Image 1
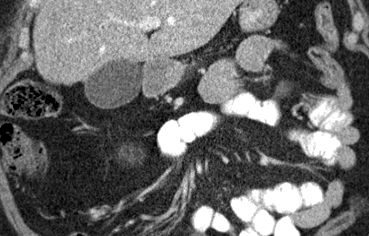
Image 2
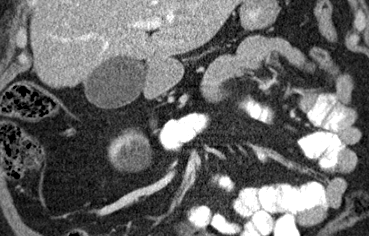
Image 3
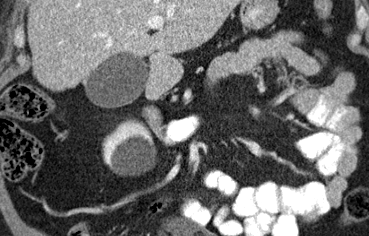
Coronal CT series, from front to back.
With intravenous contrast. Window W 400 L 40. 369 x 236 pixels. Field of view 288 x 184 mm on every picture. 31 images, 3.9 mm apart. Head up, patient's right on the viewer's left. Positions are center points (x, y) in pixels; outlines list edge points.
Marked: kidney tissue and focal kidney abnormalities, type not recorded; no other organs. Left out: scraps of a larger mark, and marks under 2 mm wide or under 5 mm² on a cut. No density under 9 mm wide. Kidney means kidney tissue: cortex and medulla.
The right kidney comes into view on image 2. On image 2, right kidney outline (133, 132) (143, 136) (146, 139) (147, 144) (146, 145) (138, 142) (134, 142) (125, 145) (118, 152) (117, 157) (113, 161) (110, 154) (110, 150) (115, 140) (126, 133) (132, 133). The right kidney shows a focal abnormality that goes on past image 3.
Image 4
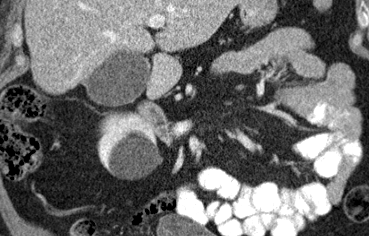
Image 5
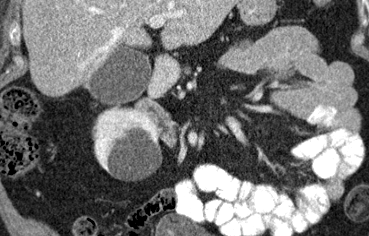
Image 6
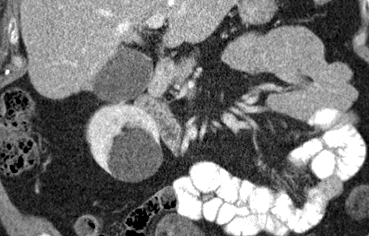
On image 4, right kidney outline (125, 116) (140, 117) (150, 124) (154, 129) (155, 140) (157, 146) (146, 136) (141, 134) (135, 133) (125, 137) (115, 145) (110, 153) (110, 170) (101, 162) (99, 148) (102, 139) (103, 128) (108, 120) (115, 117). A focal abnormality on the right continues beyond image 6.
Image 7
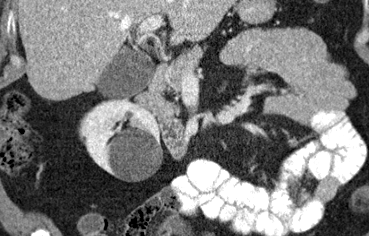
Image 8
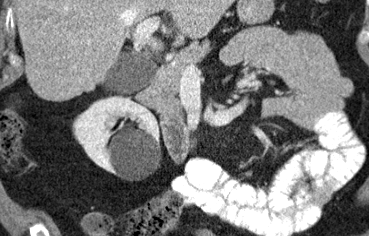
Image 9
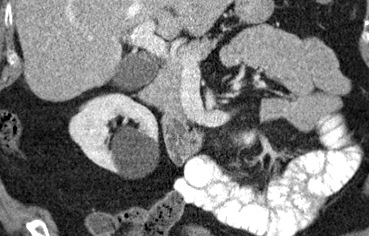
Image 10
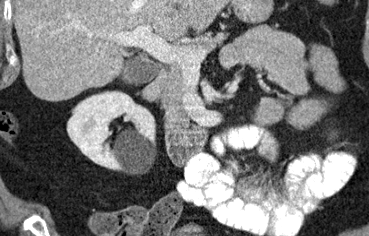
Image 8: right kidney outline (112, 97) (124, 97) (146, 108) (157, 121) (160, 132) (159, 146) (150, 135) (139, 129) (135, 120) (132, 117) (125, 115) (118, 118) (111, 127) (108, 137) (111, 140) (109, 155) (114, 173) (101, 167) (89, 156) (83, 146) (78, 141) (74, 131) (75, 122) (77, 119) (91, 106) (107, 98). The right kidney has a focal abnormality of 5 x 4 mm, on image 7 at center (84, 139). Another focal abnormality on the right continues beyond image 10.
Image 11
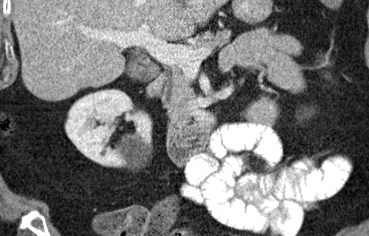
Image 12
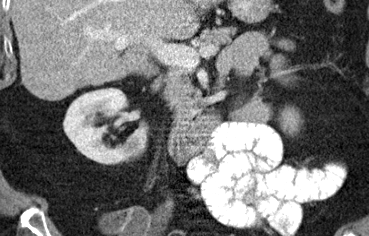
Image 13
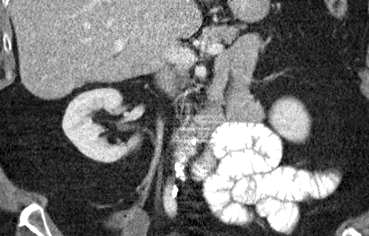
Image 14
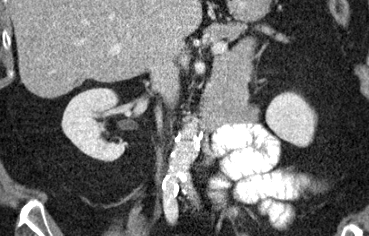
Left kidney: first seen on image 12. On image 12, right kidney center (106, 126) and left kidney center (290, 121). The right kidney has a focal abnormality of 43 x 42 mm, seen from image 2 to 11; on image 7 it is at outline (125, 128) (137, 128) (152, 135) (162, 150) (162, 162) (155, 172) (152, 175) (138, 182) (126, 182) (117, 177) (112, 173) (108, 164) (109, 144) (112, 139); average density 10 HU, hypodense to the adjacent parenchyma (165 HU). The left kidney has a focal abnormality of 6 x 4 mm, anterior lower third, on image 12 at center (289, 127).
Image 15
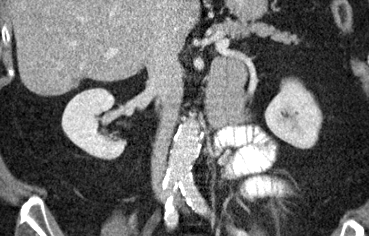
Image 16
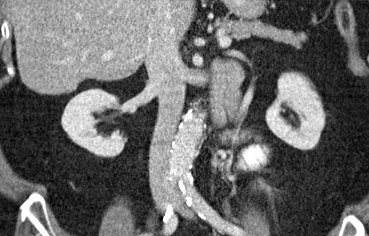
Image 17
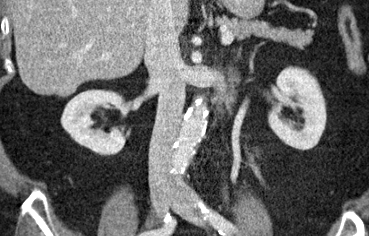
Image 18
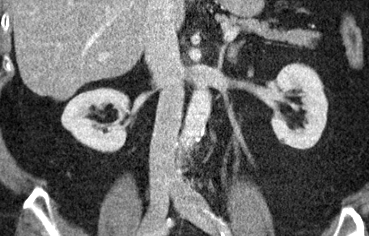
On image 18, right kidney center (94, 120) and left kidney center (299, 107). The left kidney has a focal abnormality of 8 x 6 mm, medial lower third, on images 17 to 18, widest on image 18 at center (283, 141).
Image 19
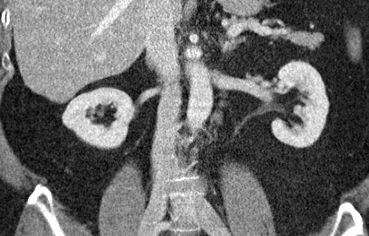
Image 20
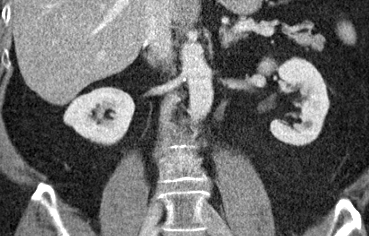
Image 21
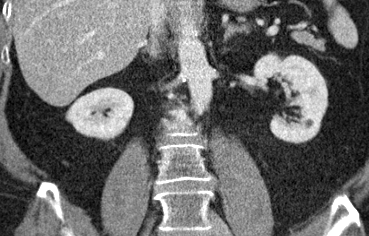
Image 19: right kidney center (97, 118) and left kidney center (300, 104). The left kidney has a focal abnormality of 8 x 6 mm, posterolateral lower third, on images 20 to 21, widest on image 21 at center (309, 123).
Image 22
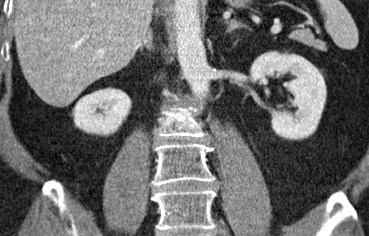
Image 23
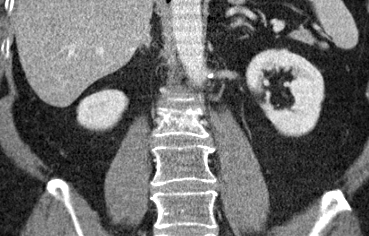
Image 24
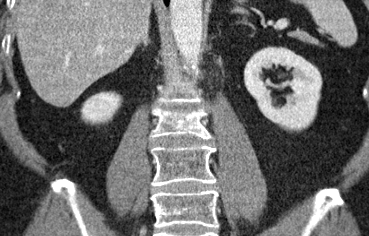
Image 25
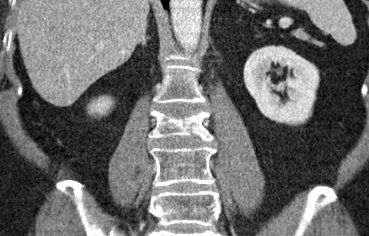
Image 24: right kidney center (101, 107) and left kidney center (283, 89). The right kidney ends on image 25.
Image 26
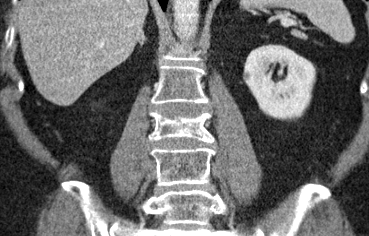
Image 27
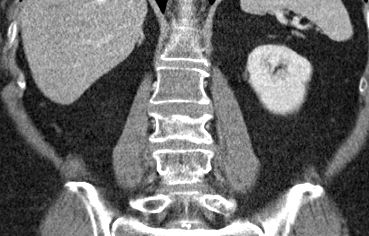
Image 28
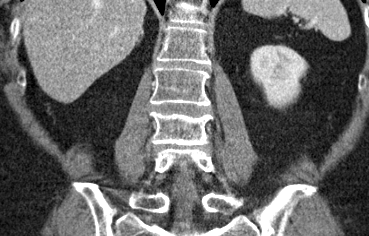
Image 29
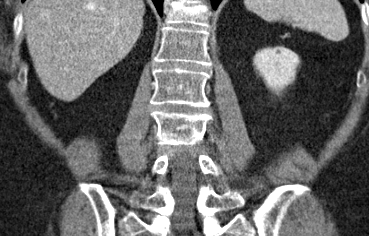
On image 29, left kidney center (276, 70). 8 x 6 mm focal abnormality of the left kidney, medial upper third, on images 26 to 27, widest on image 27 at center (247, 75). Focal abnormality of the left kidney, posterior upper third, 5 x 4 mm, on image 29 at center (278, 52).
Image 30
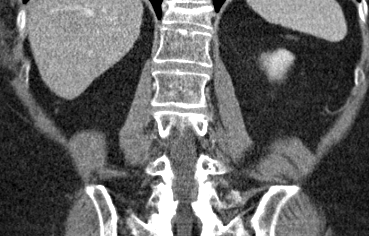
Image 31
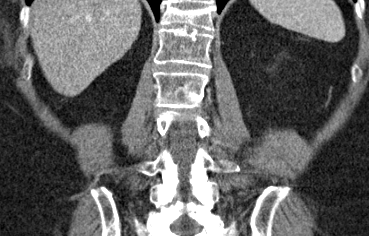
Left kidney: last seen on image 30.
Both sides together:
Right kidney: about 120 mL of kidney tissue, two marked focal abnormalities.
Left kidney: about 10 cm long, about 120 mL of kidney tissue, five marked focal abnormalities.